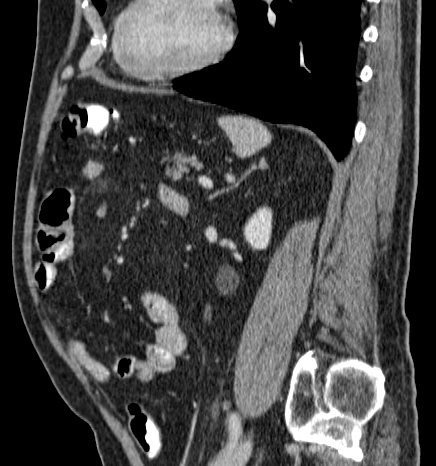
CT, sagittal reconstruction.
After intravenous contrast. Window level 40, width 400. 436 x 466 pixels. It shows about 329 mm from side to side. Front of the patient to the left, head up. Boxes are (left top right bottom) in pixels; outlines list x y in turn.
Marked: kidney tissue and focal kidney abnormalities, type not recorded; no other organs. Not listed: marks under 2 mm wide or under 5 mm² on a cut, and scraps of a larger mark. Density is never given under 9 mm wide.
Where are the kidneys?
The left renal parenchyma is at (242 207 274 251).
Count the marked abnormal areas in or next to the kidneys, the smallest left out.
None.
The left kidney shows no marked lesion here.